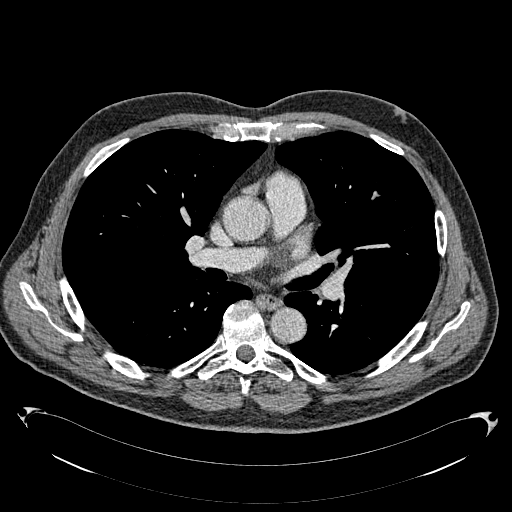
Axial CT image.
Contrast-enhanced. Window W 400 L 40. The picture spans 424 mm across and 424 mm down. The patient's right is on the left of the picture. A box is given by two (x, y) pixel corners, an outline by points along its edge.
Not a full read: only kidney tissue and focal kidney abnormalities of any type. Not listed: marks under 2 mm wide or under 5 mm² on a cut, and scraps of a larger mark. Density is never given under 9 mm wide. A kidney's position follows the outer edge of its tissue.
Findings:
This slice is about 15 cm above the level of the kidney and shows no kidney.